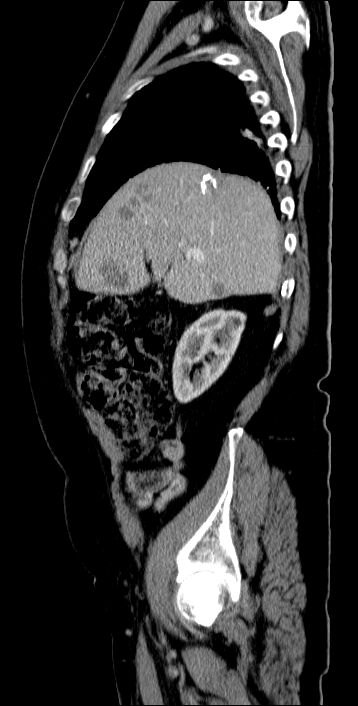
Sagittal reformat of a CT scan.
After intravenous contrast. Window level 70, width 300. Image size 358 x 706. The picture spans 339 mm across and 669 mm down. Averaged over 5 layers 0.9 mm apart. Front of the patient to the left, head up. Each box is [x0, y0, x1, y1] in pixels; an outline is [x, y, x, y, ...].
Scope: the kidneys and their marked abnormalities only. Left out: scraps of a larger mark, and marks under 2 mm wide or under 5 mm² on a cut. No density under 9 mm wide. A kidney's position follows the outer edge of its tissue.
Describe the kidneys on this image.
The right renal parenchyma is at [170, 306, 248, 405].
9 x 8 mm focal abnormality of the right kidney, posterior upper pole, at [232, 317, 242, 328].